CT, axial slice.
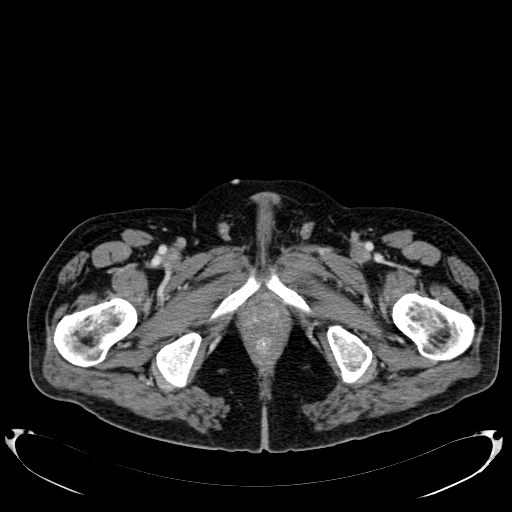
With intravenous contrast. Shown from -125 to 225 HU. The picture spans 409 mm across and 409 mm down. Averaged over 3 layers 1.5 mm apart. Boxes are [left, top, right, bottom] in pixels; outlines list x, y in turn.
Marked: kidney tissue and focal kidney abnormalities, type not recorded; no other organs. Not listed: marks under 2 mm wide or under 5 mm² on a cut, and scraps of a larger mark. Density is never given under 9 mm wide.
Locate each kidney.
No kidney is on this slice, which lies roughly 23 cm below the level of the kidneys.
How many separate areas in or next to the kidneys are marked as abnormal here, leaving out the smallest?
None.